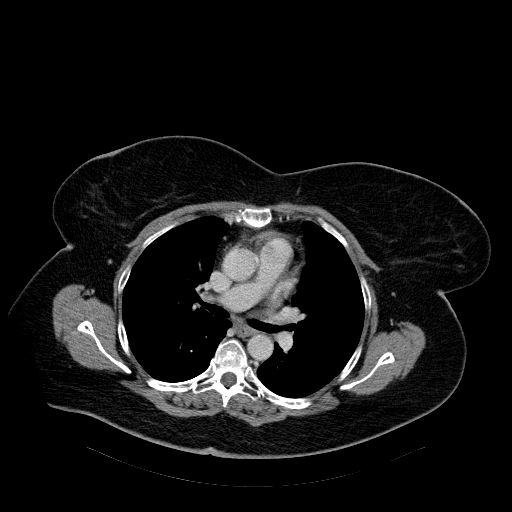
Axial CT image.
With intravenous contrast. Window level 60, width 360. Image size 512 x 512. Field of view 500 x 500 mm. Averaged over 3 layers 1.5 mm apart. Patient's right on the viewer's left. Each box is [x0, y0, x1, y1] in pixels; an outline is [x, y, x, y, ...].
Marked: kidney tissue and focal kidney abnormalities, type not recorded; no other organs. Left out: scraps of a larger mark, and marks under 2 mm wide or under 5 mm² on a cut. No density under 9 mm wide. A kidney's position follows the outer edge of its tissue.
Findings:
The slice lies above the level of the kidneys, by roughly 15 cm; no kidney tissue is cut.